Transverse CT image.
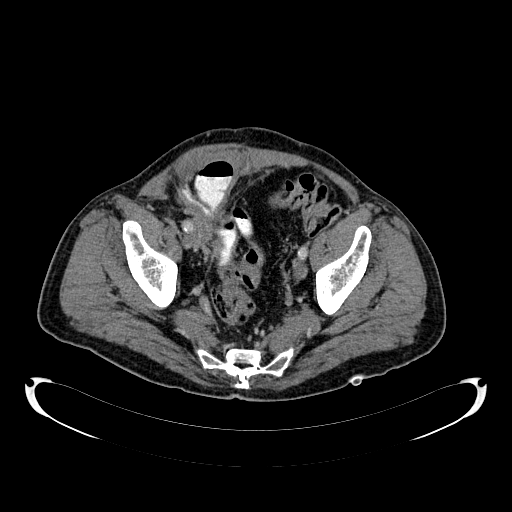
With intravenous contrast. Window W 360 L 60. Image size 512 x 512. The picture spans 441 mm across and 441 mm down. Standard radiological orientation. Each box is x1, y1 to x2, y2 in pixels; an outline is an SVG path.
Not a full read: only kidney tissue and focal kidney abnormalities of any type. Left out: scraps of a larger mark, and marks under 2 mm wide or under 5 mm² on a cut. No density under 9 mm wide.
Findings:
The slice lies below the level of the kidneys, by roughly 8 cm; no kidney tissue is cut.